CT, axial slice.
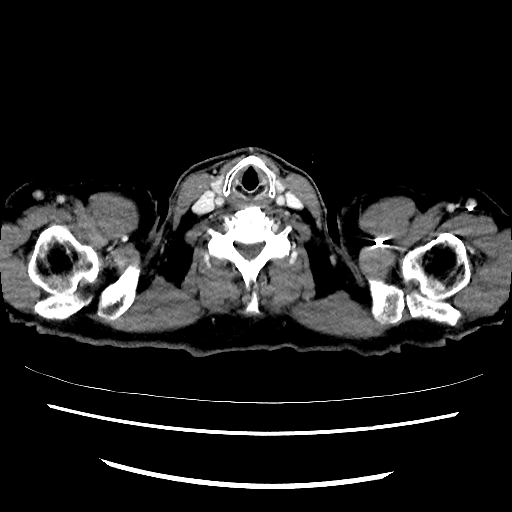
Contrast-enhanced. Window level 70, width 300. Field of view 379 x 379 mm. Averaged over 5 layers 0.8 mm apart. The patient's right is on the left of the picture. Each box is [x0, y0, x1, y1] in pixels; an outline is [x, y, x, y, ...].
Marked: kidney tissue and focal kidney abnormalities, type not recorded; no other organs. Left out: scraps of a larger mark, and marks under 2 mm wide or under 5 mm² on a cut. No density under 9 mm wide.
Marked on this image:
The slice lies above the level of the kidneys, by roughly 32 cm; no kidney tissue is cut.